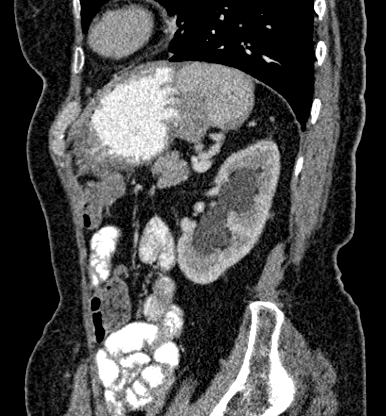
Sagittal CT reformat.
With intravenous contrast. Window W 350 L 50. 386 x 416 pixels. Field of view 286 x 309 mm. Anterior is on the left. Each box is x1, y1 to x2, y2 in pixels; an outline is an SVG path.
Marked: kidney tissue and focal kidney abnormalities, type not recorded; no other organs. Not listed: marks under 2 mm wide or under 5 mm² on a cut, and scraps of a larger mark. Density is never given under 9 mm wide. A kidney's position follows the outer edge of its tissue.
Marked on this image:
Left kidney tissue: outline M260 141L273 142L279 151L280 157V174L277 181V188L271 202V208L269 216L267 218L266 225L248 253L227 269L219 277L218 280L206 284L191 281L185 275L178 261L177 246L179 239L183 234V219L188 218L192 220L195 224L194 245L196 253L210 255L213 253L214 249L227 248L229 246V240L232 237V233L228 225L234 216H243L249 212L253 206L259 188L258 175L260 172L253 168H243L237 170L223 184H217L215 182V176L224 162L234 153L241 149L254 145Z.
No focal lesion is recorded in the left kidney on this cut.